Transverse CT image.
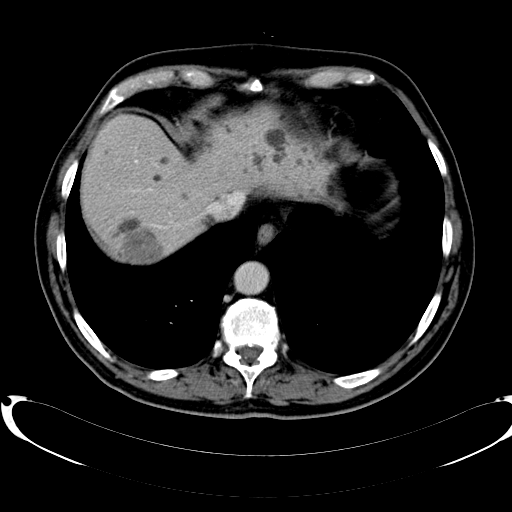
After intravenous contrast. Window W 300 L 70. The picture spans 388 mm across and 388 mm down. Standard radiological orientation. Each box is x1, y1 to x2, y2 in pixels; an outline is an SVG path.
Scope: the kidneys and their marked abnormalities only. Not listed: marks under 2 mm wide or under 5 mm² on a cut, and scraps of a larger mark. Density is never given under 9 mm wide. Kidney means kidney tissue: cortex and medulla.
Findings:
The slice lies above the level of the kidneys, by about 7 cm; no kidney tissue is cut.